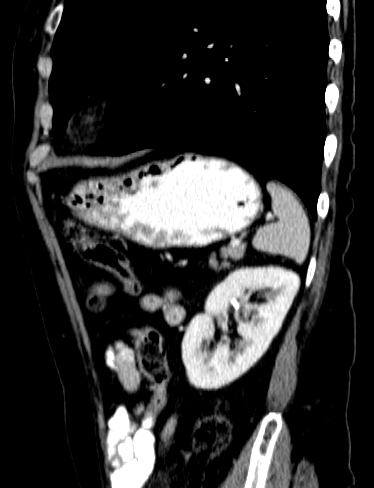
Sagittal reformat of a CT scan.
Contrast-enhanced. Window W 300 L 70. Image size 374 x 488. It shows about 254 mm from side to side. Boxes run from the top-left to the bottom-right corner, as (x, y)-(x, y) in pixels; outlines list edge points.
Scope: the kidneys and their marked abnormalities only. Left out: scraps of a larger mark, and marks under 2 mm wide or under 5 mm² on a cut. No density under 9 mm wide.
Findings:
The left renal parenchyma is at (180, 264)-(303, 392).
The left kidney shows no marked focal lesion here.